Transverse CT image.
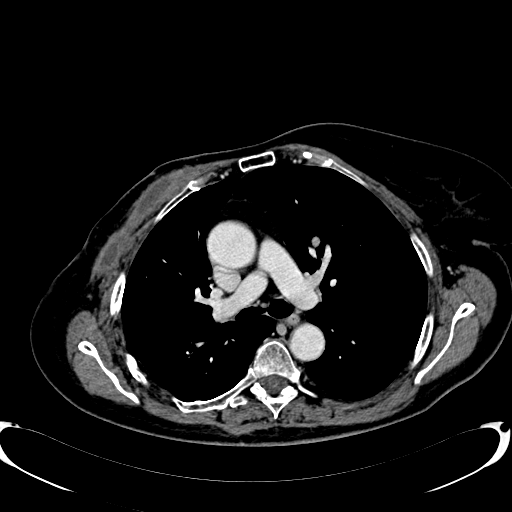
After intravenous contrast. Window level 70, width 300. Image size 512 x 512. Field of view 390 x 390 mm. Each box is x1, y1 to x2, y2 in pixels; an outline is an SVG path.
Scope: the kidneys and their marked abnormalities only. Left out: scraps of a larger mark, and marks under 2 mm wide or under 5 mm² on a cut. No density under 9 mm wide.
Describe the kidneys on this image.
The slice lies above the level of the kidney, by about 17 cm; no kidney tissue is cut.